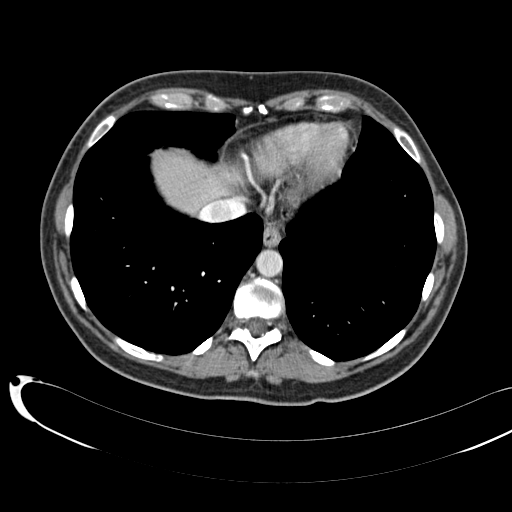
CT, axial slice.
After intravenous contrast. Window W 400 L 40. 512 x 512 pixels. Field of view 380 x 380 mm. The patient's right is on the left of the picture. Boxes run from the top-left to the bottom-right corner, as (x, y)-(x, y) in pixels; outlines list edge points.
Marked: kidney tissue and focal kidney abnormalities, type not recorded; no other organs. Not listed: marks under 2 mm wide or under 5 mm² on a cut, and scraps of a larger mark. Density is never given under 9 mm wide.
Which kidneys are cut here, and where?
The slice lies above the level of the kidneys, by roughly 5 cm; no kidney tissue is cut.
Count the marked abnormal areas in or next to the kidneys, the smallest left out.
None.